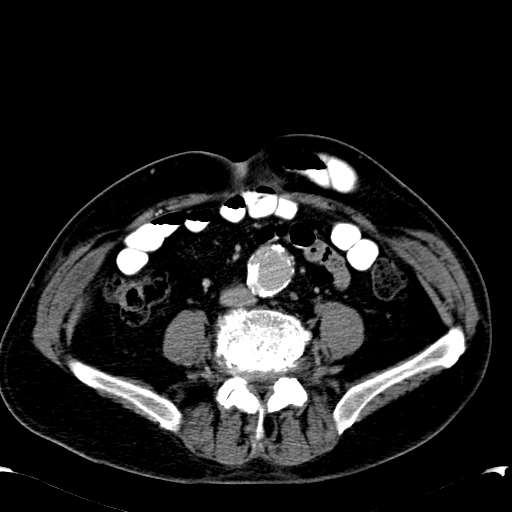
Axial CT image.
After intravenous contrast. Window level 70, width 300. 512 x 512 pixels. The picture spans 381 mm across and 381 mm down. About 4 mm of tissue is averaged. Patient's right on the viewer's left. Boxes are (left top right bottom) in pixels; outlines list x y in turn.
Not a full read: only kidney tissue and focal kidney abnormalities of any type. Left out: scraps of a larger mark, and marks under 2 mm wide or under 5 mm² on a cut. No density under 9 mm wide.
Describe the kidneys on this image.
This slice is roughly 3 cm below the level of the kidneys and shows no kidney.